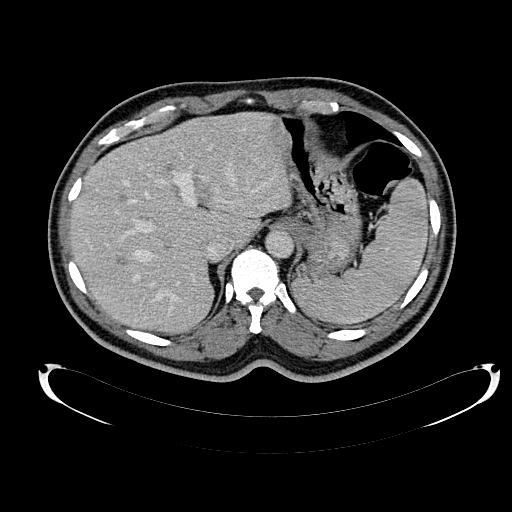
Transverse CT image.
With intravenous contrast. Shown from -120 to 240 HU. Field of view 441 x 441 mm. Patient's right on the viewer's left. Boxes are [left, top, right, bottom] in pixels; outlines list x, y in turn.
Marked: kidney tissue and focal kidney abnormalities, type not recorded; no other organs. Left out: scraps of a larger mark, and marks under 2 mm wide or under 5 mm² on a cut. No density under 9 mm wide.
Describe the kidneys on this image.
The slice lies above the level of the kidneys, by less than 3 cm; no kidney tissue is cut.